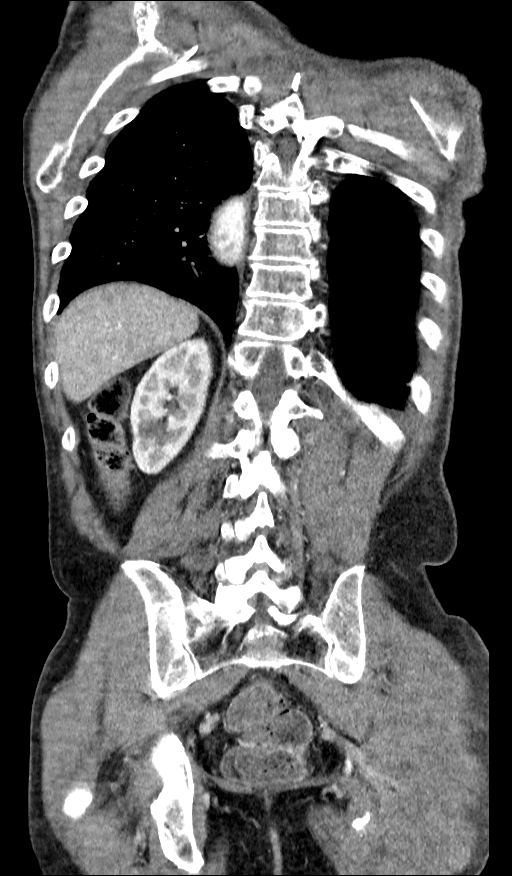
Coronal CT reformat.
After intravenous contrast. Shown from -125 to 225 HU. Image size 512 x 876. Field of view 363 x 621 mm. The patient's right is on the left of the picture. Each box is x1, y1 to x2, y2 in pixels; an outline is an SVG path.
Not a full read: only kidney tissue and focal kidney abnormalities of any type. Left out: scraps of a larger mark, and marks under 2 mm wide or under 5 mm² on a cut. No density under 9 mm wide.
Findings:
Right kidney tissue: x1=128 y1=337 x2=214 y2=476. No left kidney on this image.
25 by 19 mm abnormality of the right kidney, lateral part, at x1=138 y1=414 x2=171 y2=441; about 35 HU inside, lower than the kidney tissue beside it (about 130 HU).